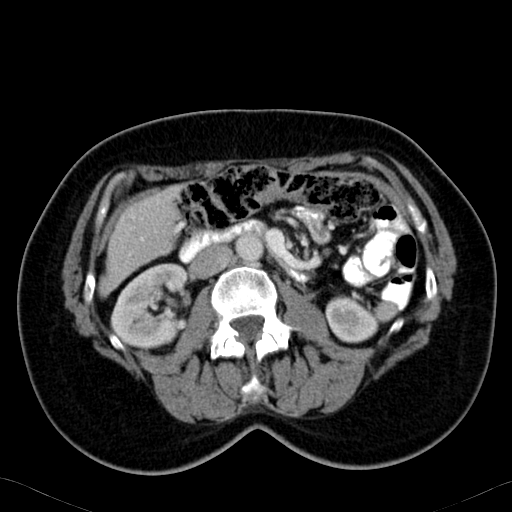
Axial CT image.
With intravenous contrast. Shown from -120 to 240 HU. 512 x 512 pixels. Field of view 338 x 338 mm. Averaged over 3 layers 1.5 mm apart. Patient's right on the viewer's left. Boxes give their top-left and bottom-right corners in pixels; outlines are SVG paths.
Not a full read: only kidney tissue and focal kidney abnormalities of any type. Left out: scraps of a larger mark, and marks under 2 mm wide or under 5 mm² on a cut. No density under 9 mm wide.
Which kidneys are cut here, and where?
Right kidney tissue: outline M161 264H178L177 265L187 275V281L182 287H175L173 284L169 282L168 283V287L166 283L165 286L160 287L155 292L152 304L148 310L153 317L166 315L170 317V319L173 321L177 328L174 338L171 342L153 349H140L129 346L115 333L113 328H111L112 311L118 297L126 288V285L128 283L141 275L146 270Z; the slice crosses its middle third. Left kidney tissue: outline M337 297H348L363 306L373 315L379 326V330L364 341L355 343H346L337 338L329 325L326 314V307L329 302Z; the slice crosses its lower third.
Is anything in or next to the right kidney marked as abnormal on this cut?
No. The right kidney shows no marked focal abnormality here.
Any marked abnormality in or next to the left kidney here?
No. No focal abnormality is marked in the left kidney on this image.